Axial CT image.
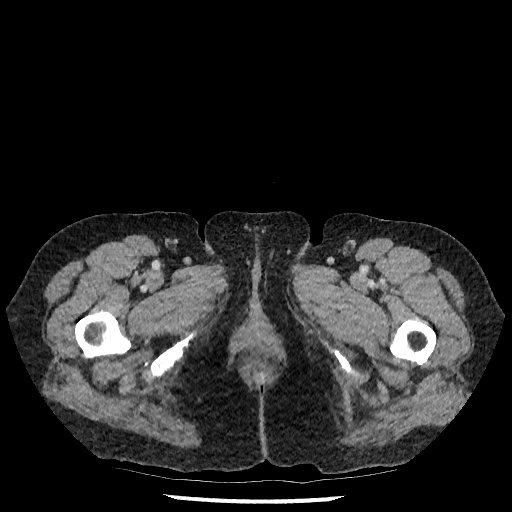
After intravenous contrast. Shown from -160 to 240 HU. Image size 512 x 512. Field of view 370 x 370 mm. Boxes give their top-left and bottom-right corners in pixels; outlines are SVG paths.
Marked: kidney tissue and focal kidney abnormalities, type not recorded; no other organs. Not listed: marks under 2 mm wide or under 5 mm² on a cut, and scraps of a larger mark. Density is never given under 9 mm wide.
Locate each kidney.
No kidney is on this slice, which lies about 21 cm below the level of the kidneys.
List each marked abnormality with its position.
None.